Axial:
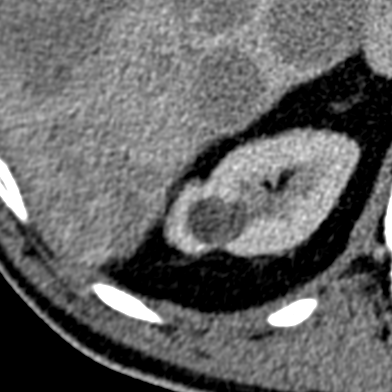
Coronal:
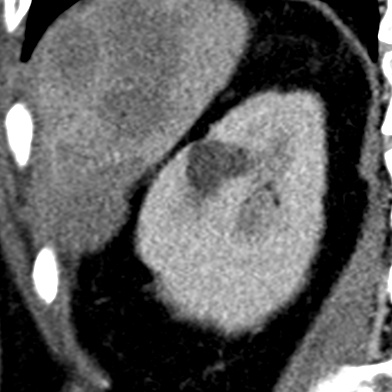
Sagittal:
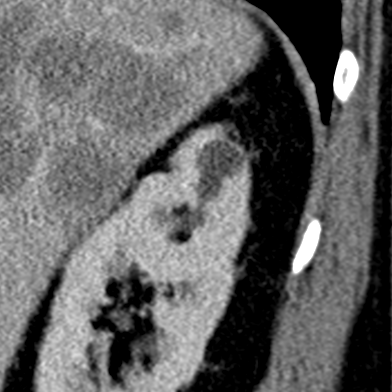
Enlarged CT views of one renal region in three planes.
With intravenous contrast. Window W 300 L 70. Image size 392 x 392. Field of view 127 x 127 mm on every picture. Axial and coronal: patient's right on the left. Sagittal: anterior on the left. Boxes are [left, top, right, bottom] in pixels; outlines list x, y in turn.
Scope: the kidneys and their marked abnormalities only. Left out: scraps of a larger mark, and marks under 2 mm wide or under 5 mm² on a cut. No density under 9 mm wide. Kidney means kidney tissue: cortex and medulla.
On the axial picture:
Right kidney tissue: outline [295, 131, 326, 131, 329, 134, 349, 138, 354, 144, 357, 144, 359, 148, 357, 166, 352, 170, 348, 184, 343, 188, 341, 197, 336, 200, 336, 204, 332, 210, 327, 213, 325, 220, 320, 223, 307, 238, 295, 247, 284, 252, 261, 254, 259, 256, 238, 256, 231, 252, 189, 254, 184, 253, 180, 247, 175, 245, 168, 236, 168, 219, 172, 216, 177, 198, 185, 187, 196, 180, 206, 180, 217, 165, 224, 161, 236, 149, 256, 143, 258, 140, 287, 136], cut through its upper pole.
- The right kidney has a focal lesion of 21 by 16 mm, posterolateral part, outline [200, 198, 219, 198, 228, 204, 238, 199, 244, 200, 250, 207, 251, 220, 244, 232, 235, 240, 226, 243, 206, 243, 199, 241, 195, 238, 188, 225, 187, 213, 190, 205]; attenuation near 15 HU, hypodense to the adjacent parenchyma (110 HU).
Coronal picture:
Right kidney tissue: outline [272, 86, 279, 86, 286, 91, 299, 90, 311, 93, 323, 107, 326, 132, 326, 183, 323, 200, 322, 234, 306, 278, 299, 292, 289, 303, 269, 316, 262, 327, 249, 333, 227, 335, 215, 328, 205, 327, 179, 314, 175, 307, 162, 294, 158, 277, 142, 256, 137, 244, 141, 225, 140, 219, 143, 206, 159, 173, 183, 149, 189, 149, 186, 167, 187, 180, 190, 187, 189, 194, 197, 203, 201, 203, 212, 196, 223, 181, 243, 175, 249, 170, 250, 160, 245, 149, 242, 147, 229, 147, 216, 141, 208, 141, 207, 137, 219, 122, 235, 107, 254, 93, 264, 91].
The right kidney has a focal lesion of 24 by 19 mm, lateral part, outline [198, 139, 217, 140, 230, 146, 242, 146, 247, 149, 251, 159, 251, 168, 246, 175, 226, 181, 221, 186, 218, 193, 202, 205, 195, 204, 189, 198, 189, 188, 185, 173, 191, 144].
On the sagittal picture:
Right kidney tissue: outline [205, 129, 220, 129, 229, 141, 223, 142, 217, 140, 211, 142, 202, 150, 198, 157, 198, 164, 201, 173, 197, 191, 201, 200, 206, 202, 214, 198, 221, 190, 223, 181, 237, 174, 243, 168, 242, 152, 244, 150, 252, 154, 252, 167, 247, 174, 250, 191, 247, 201, 246, 229, 235, 259, 234, 277, 230, 287, 229, 299, 219, 319, 217, 328, 205, 345, 204, 361, 195, 377, 180, 391, 37, 391, 36, 377, 38, 361, 47, 330, 50, 326, 55, 296, 62, 285, 66, 263, 79, 246, 104, 221, 118, 212, 131, 199, 139, 186, 148, 177, 170, 166, 172, 157, 184, 141] (cut off by the picture's edge).
The right kidney has a focal lesion of 21 by 15 mm, posterior upper pole, outline [214, 140, 224, 141, 236, 147, 244, 156, 244, 167, 237, 175, 226, 179, 218, 196, 205, 203, 198, 198, 197, 194, 197, 184, 200, 177, 200, 170, 197, 160, 203, 147].
The focal lesion at [185, 196, 253, 245] (axial), [183, 137, 253, 207] (coronal) and [195, 138, 246, 205] (sagittal) is one and the same: right kidney, posterolateral upper pole, 21 mm wide, 15 mm deep and 21 mm tall on these cuts.